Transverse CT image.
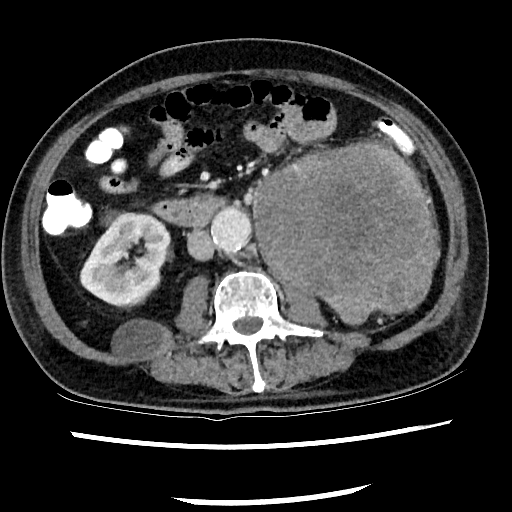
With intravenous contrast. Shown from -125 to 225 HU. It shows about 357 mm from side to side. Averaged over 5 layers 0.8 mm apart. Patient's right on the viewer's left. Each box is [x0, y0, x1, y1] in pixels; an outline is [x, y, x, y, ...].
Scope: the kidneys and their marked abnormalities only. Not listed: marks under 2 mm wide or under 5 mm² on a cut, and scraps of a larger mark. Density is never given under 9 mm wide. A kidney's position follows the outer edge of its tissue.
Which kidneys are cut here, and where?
Right kidney tissue: outline [123, 213, 145, 215, 155, 219, 168, 232, 171, 241, 169, 243, 168, 257, 159, 270, 160, 283, 157, 288, 149, 294, 141, 303, 118, 306, 110, 304, 100, 299, 87, 290, 80, 281, 80, 273, 86, 261, 89, 259, 96, 243, 102, 237, 106, 230]. On the left, this cut meets only the focal abnormality; it joins the kidney tissue on other slices.
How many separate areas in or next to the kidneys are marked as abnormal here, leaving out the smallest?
Two.
Right renal focal abnormality, at [102, 210, 123, 229]; only its edge is cut here.
139 by 124 mm focal abnormality of the left kidney, outline [375, 139, 382, 139, 392, 144, 397, 153, 401, 155, 403, 159, 411, 164, 416, 170, 428, 197, 431, 210, 436, 221, 439, 242, 438, 257, 425, 296, 417, 307, 400, 313, 384, 313, 381, 311, 375, 311, 369, 315, 365, 323, 363, 324, 347, 324, 343, 320, 338, 311, 329, 303, 307, 295, 293, 288, 284, 286, 281, 283, 271, 268, 260, 245, 254, 218, 254, 202, 257, 189, 261, 182, 267, 176, 289, 165, 306, 152, 311, 150, 323, 150, 328, 148, 341, 149, 353, 144, 363, 144]; average density 55 HU.